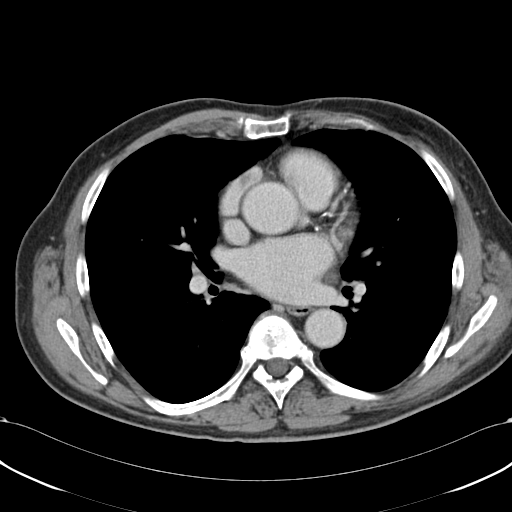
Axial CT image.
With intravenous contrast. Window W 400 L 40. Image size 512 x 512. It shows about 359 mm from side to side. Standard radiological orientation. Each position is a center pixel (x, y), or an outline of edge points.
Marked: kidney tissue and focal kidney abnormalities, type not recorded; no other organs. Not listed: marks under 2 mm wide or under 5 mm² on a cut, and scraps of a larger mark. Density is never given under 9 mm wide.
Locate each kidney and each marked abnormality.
This slice is about 15 cm above the level of the kidneys and shows no kidney.